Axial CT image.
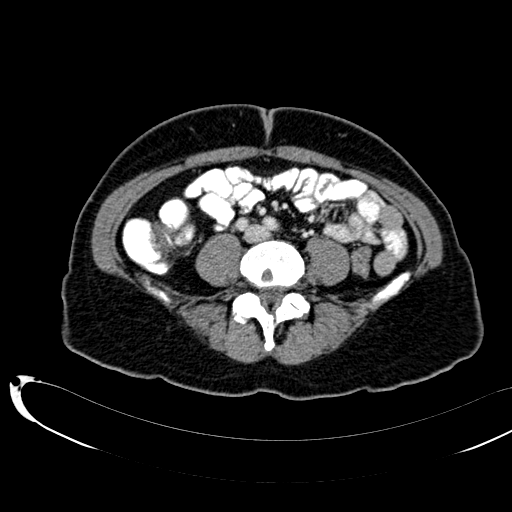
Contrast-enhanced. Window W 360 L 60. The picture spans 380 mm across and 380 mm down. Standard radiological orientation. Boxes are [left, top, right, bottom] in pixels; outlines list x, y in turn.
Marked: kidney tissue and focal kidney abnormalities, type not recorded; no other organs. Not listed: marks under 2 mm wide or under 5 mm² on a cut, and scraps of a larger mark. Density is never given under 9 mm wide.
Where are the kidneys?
This slice is less than 3 cm below the level of the kidneys and shows no kidney.
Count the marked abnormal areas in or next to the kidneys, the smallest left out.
None.